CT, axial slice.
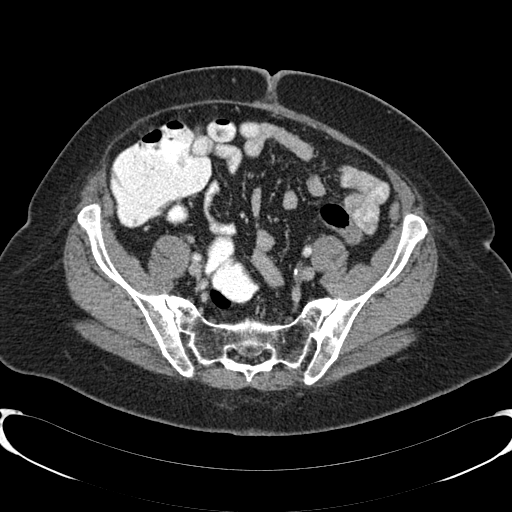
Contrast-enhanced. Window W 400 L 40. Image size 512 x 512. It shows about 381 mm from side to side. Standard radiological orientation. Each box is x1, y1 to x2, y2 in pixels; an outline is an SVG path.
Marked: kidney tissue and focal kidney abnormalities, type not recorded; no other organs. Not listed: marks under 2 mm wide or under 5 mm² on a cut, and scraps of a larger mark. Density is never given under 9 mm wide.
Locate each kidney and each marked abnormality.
No kidney is on this slice, which lies roughly 8 cm below the level of the kidneys.